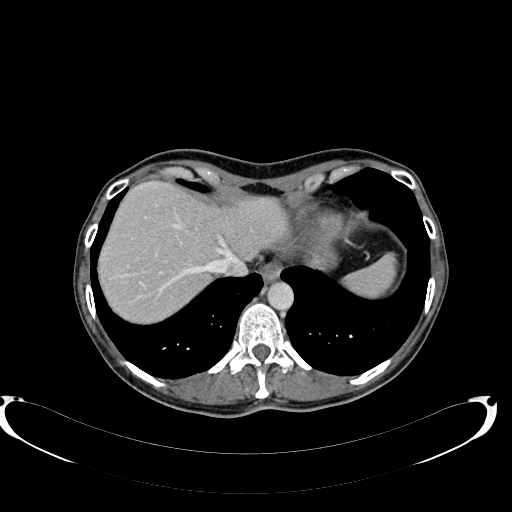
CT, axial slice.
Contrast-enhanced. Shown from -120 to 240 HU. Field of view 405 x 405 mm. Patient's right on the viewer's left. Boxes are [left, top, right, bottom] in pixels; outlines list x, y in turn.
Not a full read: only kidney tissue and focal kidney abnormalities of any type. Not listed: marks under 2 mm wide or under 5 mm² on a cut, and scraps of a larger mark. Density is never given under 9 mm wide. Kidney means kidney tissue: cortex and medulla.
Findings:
This slice is roughly 3 cm above the level of the kidney and shows no kidney.